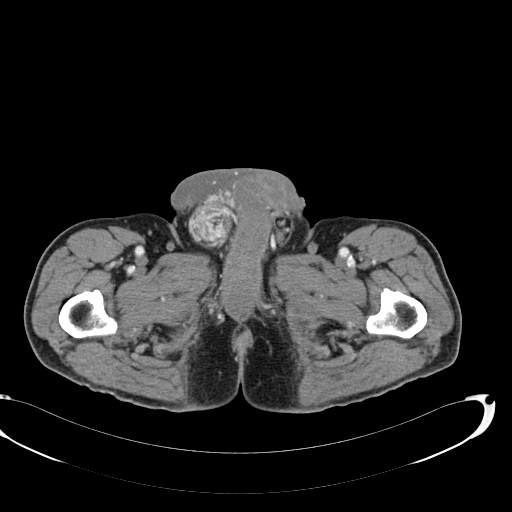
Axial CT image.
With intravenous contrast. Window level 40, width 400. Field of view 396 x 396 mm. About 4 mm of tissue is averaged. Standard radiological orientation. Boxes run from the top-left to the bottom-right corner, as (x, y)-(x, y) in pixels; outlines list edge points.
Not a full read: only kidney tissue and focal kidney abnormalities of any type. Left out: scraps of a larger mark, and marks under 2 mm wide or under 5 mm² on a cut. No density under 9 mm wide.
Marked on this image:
The slice lies below the level of the kidney, by about 23 cm; no kidney tissue is cut.